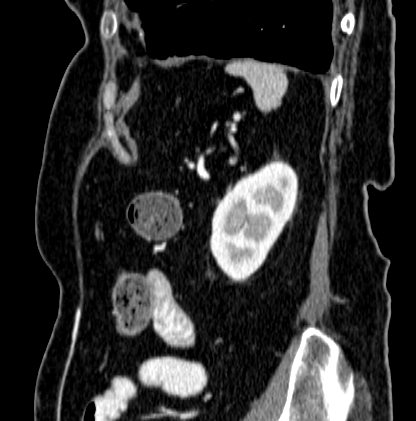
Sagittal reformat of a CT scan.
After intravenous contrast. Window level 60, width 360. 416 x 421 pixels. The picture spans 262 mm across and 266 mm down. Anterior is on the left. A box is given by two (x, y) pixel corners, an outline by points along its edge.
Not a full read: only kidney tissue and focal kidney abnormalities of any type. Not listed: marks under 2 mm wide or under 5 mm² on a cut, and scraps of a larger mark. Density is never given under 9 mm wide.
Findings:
Left kidney (209, 162)-(299, 283).
The left kidney shows no marked focal lesion here.